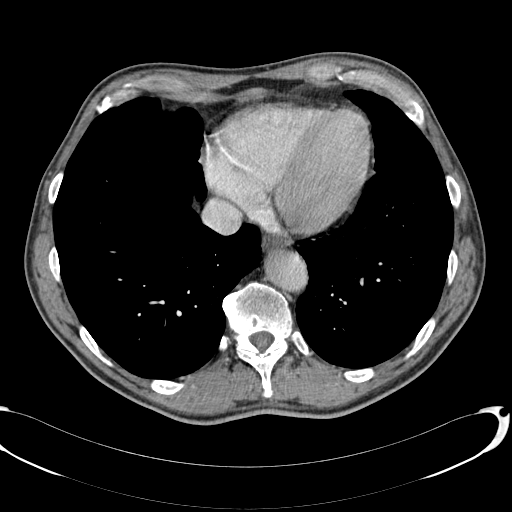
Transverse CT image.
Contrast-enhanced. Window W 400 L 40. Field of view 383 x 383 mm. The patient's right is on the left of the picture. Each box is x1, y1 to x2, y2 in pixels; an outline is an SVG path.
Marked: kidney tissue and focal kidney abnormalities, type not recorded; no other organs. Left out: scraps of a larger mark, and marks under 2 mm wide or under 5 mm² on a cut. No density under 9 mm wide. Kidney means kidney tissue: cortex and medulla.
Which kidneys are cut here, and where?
The slice lies above the level of the kidneys, by about 7 cm; no kidney tissue is cut.
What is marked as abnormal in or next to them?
None.